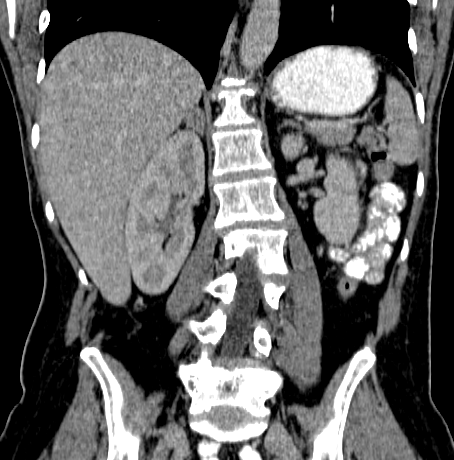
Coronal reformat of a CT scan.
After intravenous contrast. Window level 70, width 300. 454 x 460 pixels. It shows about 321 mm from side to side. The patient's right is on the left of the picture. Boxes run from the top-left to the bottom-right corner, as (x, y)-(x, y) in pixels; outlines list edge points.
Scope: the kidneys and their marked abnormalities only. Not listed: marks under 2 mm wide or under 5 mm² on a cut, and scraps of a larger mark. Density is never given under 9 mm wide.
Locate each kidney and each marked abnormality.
Right kidney (124, 130)-(207, 297). Left kidney tissue: in two parts, outline (287, 136) (297, 136) (299, 138) (303, 139) (303, 146) (304, 147) (300, 155) (296, 159) (287, 159) (283, 153) (282, 144) (284, 138) and outline (330, 157) (342, 157) (349, 164) (351, 168) (351, 179) (355, 185) (359, 206) (359, 227) (352, 238) (343, 244) (336, 244) (330, 240) (326, 240) (318, 229) (314, 219) (314, 210) (317, 204) (327, 192) (327, 190) (323, 183) (326, 181) (325, 179) (328, 175) (328, 159).
No focal abnormality is marked in either kidney on this image.